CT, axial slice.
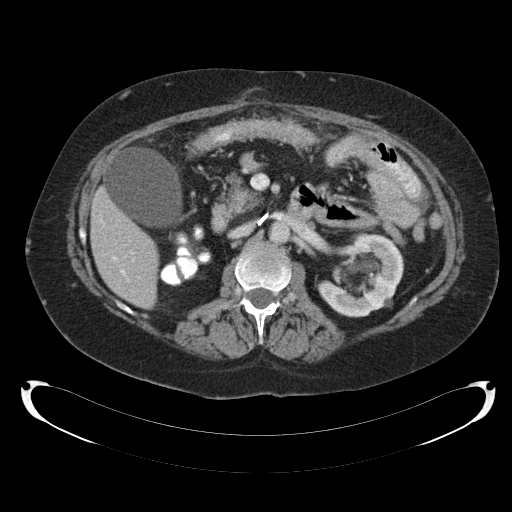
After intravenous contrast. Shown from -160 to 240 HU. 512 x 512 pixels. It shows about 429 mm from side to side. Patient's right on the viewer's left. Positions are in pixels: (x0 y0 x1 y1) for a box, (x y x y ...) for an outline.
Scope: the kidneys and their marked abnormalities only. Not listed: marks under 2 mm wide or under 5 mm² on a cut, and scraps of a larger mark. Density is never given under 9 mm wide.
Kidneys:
The right renal fossa holds no kidney. Left kidney tissue: outline (358 235 380 235 384 236 385 238 393 242 402 255 403 272 393 297 387 298 384 301 383 307 381 309 372 311 369 315 365 316 347 316 338 313 323 300 319 290 317 289 317 284 322 282 323 280 328 280 329 282 338 286 339 288 345 290 349 295 357 298 362 297 366 292 374 288 374 286 370 282 371 273 374 276 382 268 382 262 373 253 362 252 354 248 353 241), cut through its middle third.
Marked area at the sinus of the left kidney, outline (358 259 363 260 374 259 376 261 376 265 375 267 371 268 369 270 366 269 364 271 358 271 356 274 353 272 351 275 352 285 346 286 342 282 340 272 347 264 352 263 355 260); possibly part of the collecting system rather than a lesion; about 0 HU inside, darker than the nearby kidney tissue (about 90 HU). 10 by 9 mm focal abnormality of the left kidney, posterolateral part, at (382 296 394 309).
Summary: two marked areas.